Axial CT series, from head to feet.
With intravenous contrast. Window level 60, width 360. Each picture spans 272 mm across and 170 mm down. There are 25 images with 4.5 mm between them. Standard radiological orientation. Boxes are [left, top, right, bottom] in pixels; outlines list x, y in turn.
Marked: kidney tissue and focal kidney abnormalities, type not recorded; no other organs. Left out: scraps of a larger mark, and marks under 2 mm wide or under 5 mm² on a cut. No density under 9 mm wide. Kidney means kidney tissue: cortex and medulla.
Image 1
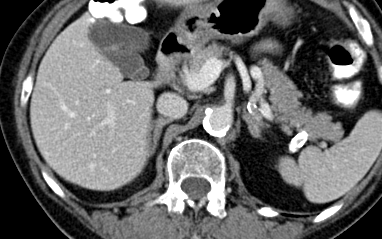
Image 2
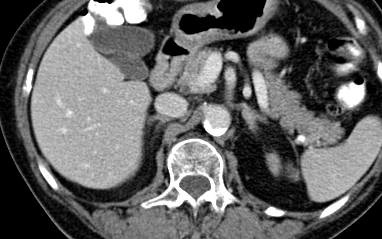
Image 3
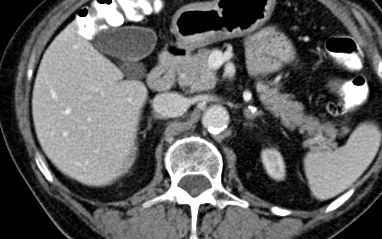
The left kidney comes into view on image 2. On image 3, left kidney [260, 147, 287, 183]. No focal lesion is marked on images 1 to 3.
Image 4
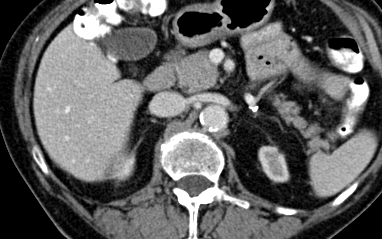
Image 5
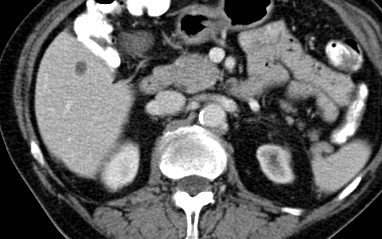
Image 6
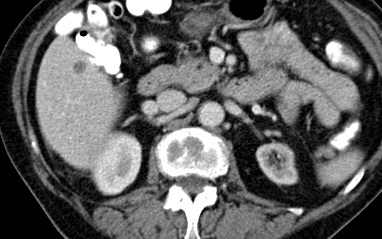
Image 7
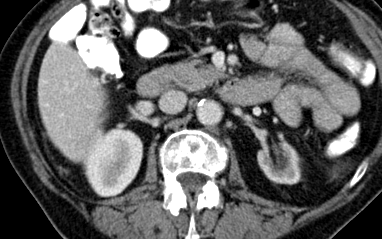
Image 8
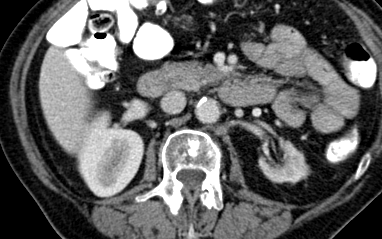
Right kidney: first seen on image 4. On image 7, right kidney [84, 127, 145, 199] and left kidney [255, 139, 303, 186]. No focal lesion is marked on images 4 to 8.
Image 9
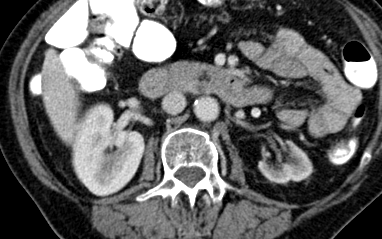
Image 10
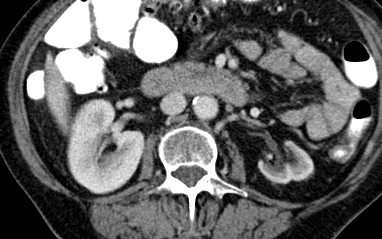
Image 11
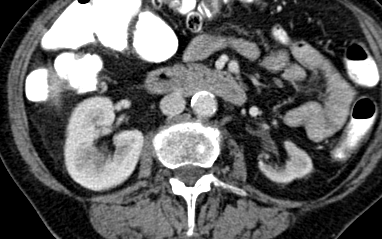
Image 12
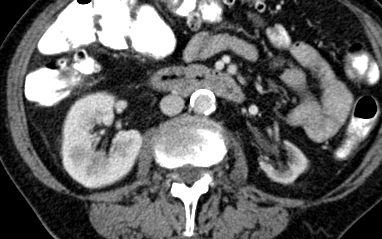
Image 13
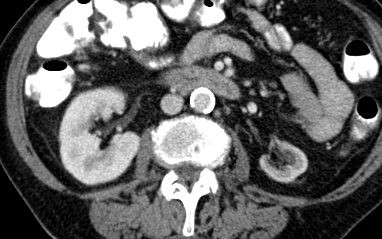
Image 13: right kidney [58, 88, 141, 186] and left kidney [258, 140, 310, 184]. No focal lesion is marked on images 9 to 13.
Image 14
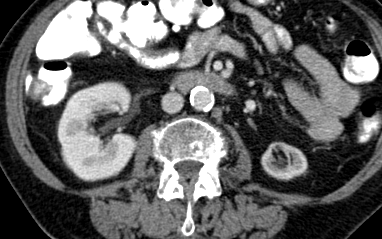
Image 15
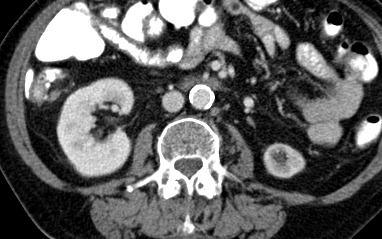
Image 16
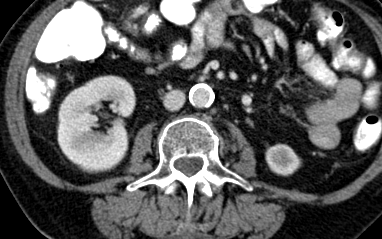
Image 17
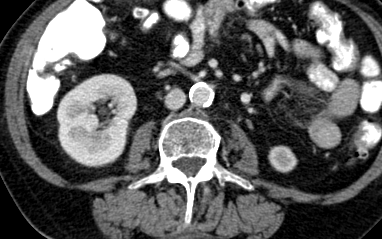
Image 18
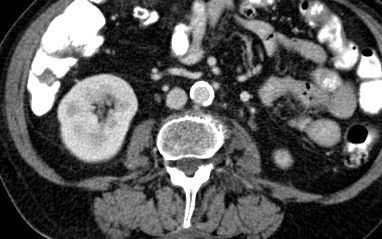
On image 16, right kidney [56, 74, 137, 172] and left kidney [264, 142, 303, 177]. Images 14 to 18: no focal lesion recorded. Left kidney: last seen on image 18.
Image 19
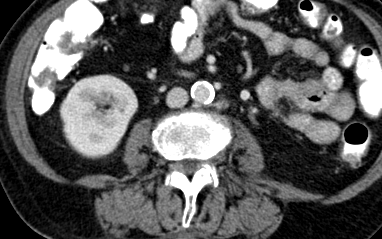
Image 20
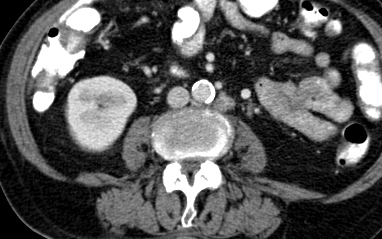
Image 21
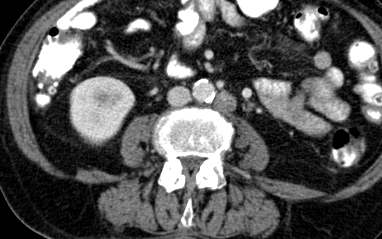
On image 20, right kidney [67, 75, 138, 152]. No focal lesion is marked on images 19 to 21.
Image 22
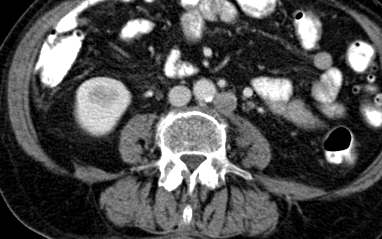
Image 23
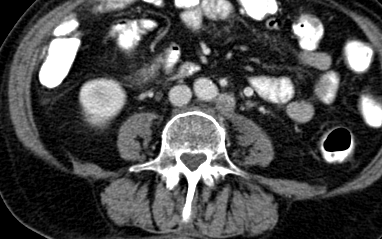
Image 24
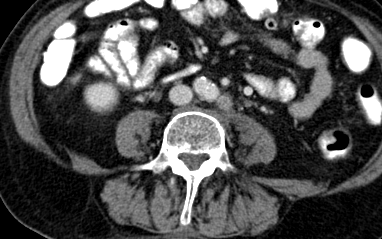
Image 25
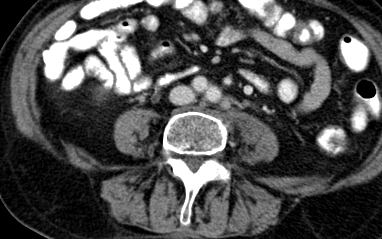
Image 24: right kidney [84, 83, 120, 112]. Images 22 to 25: no focal lesion recorded. The right kidney ends on image 24.
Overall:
The right kidney measures about 11.5 cm from pole to pole (tissue volume about 160 mL), with no marked focal lesions.
The left kidney measures about 7.5 cm from pole to pole (tissue volume about 30 mL), with no marked focal lesions.